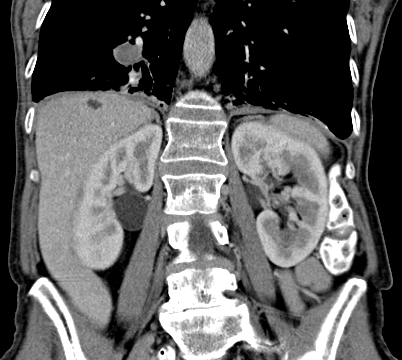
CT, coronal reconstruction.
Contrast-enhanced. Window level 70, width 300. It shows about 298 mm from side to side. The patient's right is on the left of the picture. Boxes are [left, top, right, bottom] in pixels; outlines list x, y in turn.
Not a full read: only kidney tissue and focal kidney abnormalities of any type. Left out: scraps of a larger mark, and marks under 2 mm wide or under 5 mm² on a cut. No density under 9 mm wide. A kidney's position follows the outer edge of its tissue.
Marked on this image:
The right renal parenchyma is at [72, 122, 164, 272]. Left kidney [230, 121, 331, 270].
No focal abnormality is marked in either kidney on this image.